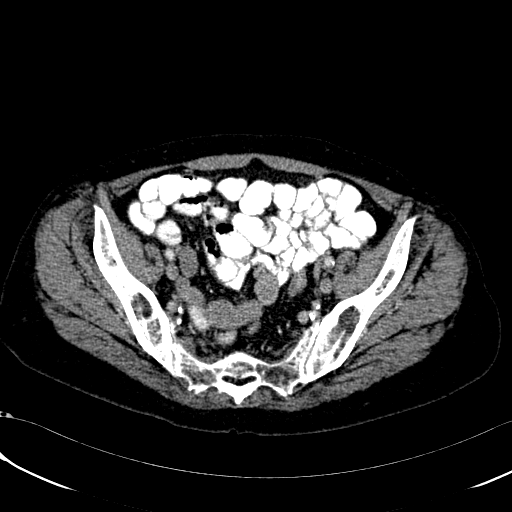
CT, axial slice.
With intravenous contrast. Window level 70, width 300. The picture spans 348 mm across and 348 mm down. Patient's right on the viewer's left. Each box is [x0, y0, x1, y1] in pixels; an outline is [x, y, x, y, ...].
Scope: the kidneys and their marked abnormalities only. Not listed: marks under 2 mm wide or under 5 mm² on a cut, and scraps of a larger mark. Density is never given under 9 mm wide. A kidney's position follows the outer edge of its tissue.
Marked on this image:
No kidney is on this slice, which lies about 9 cm below the level of the kidneys.